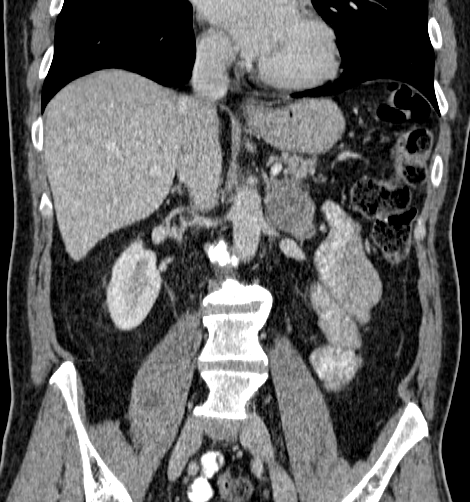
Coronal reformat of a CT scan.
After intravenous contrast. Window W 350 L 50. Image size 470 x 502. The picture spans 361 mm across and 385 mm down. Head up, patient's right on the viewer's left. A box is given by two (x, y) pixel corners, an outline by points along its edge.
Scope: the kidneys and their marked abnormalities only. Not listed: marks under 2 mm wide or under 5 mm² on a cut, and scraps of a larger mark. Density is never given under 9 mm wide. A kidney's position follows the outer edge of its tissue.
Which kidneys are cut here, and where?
The right renal parenchyma is at (105, 238)-(164, 334). The left kidney is not seen on this cut.
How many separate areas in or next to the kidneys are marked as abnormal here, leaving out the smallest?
None.
The right kidney shows no marked lesion here.